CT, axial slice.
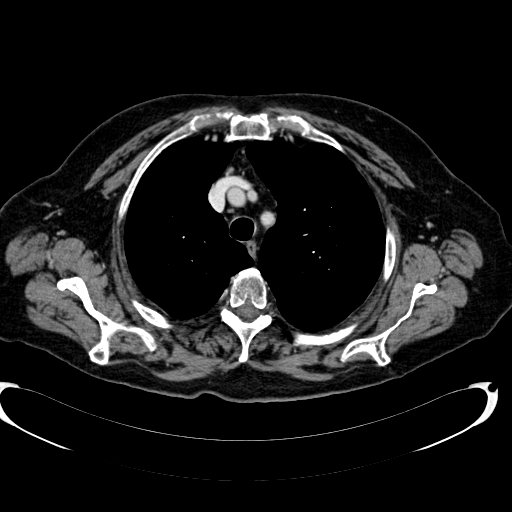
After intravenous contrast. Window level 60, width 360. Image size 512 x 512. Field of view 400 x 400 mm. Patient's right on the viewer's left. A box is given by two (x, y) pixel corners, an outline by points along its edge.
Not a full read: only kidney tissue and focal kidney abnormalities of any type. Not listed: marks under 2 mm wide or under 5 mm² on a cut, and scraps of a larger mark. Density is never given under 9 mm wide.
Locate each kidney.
The slice lies above the level of the kidneys, by about 24 cm; no kidney tissue is cut.
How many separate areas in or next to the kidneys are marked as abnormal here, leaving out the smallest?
None.